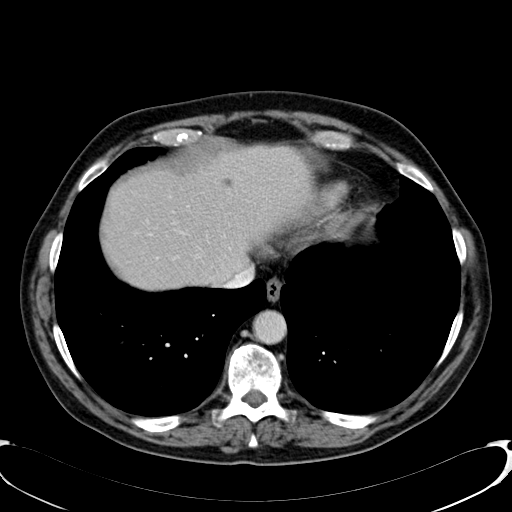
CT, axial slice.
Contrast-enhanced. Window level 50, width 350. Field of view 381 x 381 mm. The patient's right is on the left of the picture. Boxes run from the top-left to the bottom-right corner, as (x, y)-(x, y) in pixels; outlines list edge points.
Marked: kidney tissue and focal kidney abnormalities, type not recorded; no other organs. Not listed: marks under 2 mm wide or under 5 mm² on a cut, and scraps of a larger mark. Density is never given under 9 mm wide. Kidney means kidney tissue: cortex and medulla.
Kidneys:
This slice is roughly 8 cm above the level of the kidneys and shows no kidney.